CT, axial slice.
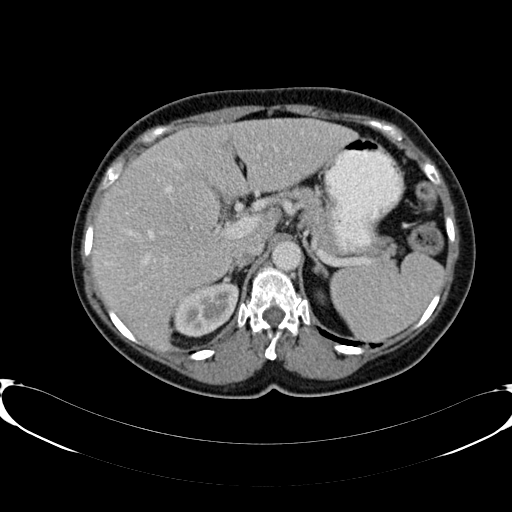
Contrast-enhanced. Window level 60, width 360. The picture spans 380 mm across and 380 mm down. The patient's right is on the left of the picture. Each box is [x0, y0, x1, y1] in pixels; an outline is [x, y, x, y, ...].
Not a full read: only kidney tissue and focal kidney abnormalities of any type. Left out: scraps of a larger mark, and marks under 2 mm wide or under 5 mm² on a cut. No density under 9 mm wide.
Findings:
Right kidney tissue: [173, 281, 241, 339]; the slice crosses its upper pole. The left kidney ends at about this level.
The right kidney shows no marked abnormality here.